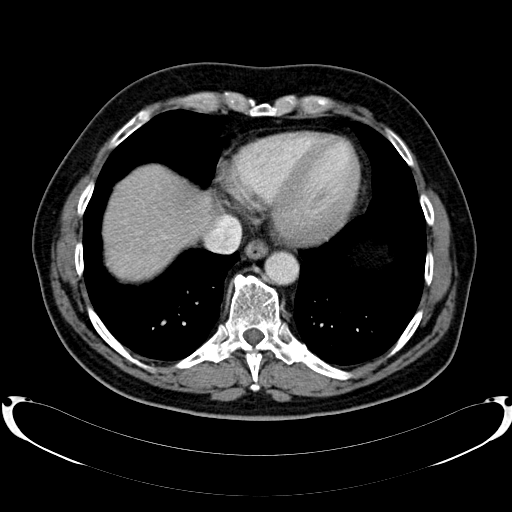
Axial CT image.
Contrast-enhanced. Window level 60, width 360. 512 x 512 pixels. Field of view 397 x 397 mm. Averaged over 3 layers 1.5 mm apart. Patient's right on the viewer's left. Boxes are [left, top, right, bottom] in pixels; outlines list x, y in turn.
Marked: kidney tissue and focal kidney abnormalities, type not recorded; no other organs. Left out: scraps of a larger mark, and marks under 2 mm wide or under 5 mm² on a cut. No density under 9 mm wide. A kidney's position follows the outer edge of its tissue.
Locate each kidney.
This slice is about 8 cm above the level of the kidneys and shows no kidney.
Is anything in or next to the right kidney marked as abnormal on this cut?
No.
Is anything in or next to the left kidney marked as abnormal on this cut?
No.